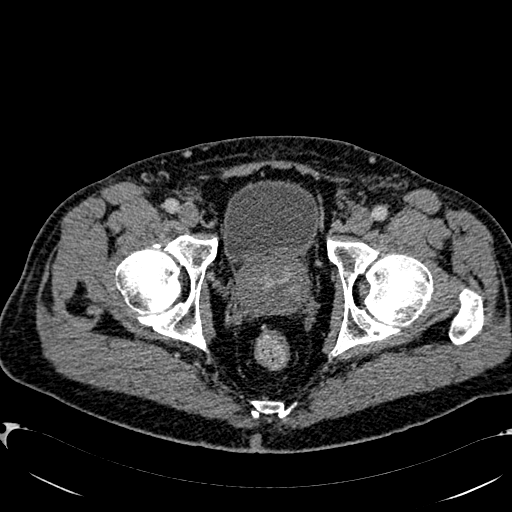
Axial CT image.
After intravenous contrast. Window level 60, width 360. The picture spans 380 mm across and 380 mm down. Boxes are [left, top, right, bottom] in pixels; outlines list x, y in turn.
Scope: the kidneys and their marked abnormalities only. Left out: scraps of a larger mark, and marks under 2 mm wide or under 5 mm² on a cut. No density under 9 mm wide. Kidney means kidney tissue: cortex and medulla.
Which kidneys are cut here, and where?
This slice is roughly 18 cm below the level of the kidney and shows no kidney.
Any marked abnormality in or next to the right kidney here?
No.
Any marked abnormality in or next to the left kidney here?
No.